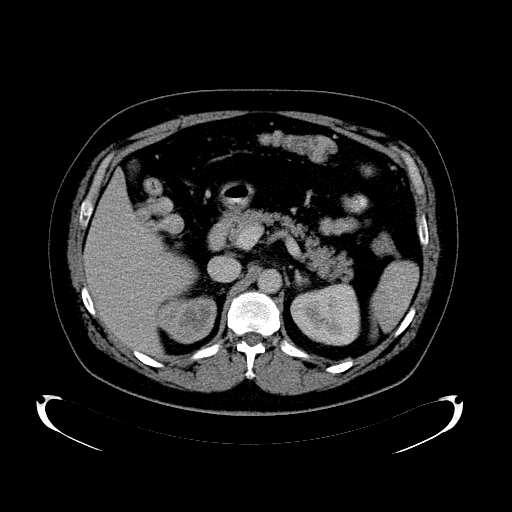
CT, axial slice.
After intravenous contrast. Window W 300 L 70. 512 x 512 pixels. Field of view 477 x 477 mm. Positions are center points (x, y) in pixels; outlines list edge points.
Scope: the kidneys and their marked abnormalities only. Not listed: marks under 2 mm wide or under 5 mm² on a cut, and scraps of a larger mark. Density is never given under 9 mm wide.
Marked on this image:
Right kidney tissue: outline (197, 298) (208, 298) (215, 303) (217, 312) (214, 323) (209, 332) (201, 340) (191, 344) (180, 343) (161, 324) (161, 312) (167, 304) (174, 300) (189, 300), at the level of its upper pole. Left kidney tissue: outline (335, 285) (347, 285) (355, 291) (358, 309) (358, 332) (350, 343) (342, 346) (328, 345) (309, 338) (297, 326) (291, 314) (292, 304) (299, 296) (307, 293) (320, 291) (327, 287), cut through its upper pole.
No focal abnormality is recorded in either kidney on this cut.